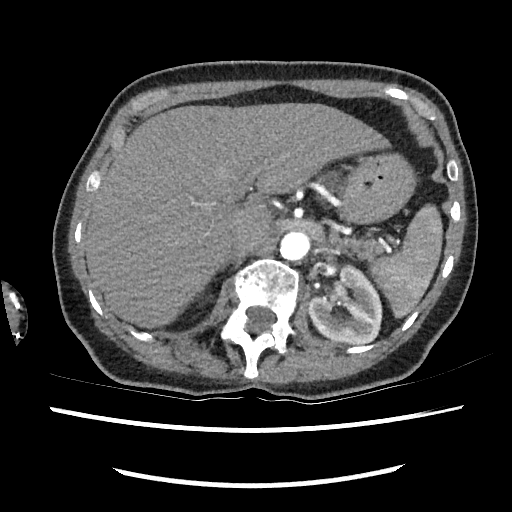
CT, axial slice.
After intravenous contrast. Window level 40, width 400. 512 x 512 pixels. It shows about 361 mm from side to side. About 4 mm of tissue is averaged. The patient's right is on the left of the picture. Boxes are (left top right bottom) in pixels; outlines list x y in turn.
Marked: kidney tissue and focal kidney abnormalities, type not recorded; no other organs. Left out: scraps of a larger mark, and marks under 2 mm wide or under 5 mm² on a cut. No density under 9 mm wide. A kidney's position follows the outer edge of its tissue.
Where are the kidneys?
This cut lies at the very end of the right kidney. Left kidney tissue: (307 265 384 346); the slice crosses its middle third.
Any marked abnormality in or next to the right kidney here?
No.
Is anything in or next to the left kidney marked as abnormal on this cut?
No. No focal abnormality is marked in the left kidney on this image.